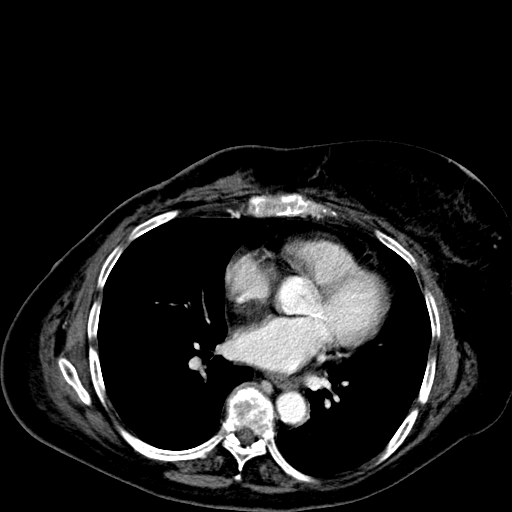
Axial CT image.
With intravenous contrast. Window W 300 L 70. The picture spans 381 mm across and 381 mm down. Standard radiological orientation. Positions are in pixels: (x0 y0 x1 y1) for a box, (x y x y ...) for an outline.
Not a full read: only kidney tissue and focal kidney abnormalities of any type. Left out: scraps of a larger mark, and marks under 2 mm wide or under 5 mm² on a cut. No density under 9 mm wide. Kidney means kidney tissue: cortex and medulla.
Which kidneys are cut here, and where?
This slice is about 9 cm above the level of the kidneys and shows no kidney.
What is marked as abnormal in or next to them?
None.